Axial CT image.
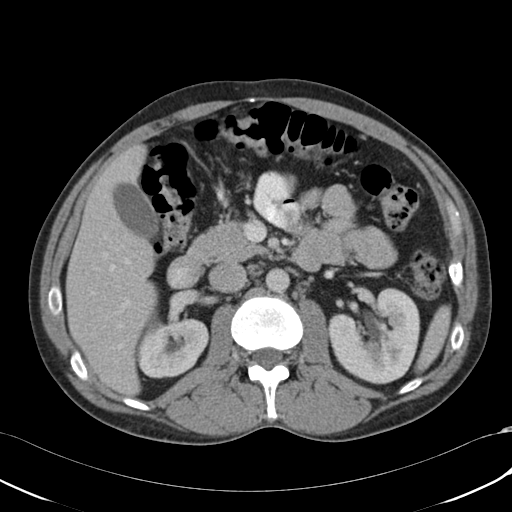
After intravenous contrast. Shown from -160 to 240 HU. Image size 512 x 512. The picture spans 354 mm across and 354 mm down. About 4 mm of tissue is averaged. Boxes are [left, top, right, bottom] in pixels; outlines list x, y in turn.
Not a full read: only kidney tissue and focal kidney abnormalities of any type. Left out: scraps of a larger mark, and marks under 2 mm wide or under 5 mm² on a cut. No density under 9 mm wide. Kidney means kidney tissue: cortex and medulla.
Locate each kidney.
Right kidney tissue: outline [186, 320, 194, 320, 202, 323, 208, 331, 208, 343, 200, 354, 196, 363, 191, 368, 185, 372, 182, 372, 178, 376, 156, 378, 147, 375, 140, 366, 139, 356, 141, 344, 147, 334, 152, 329, 157, 327, 169, 327, 177, 325]. Left kidney tissue: outline [384, 289, 397, 289, 407, 295, 415, 304, 419, 313, 419, 337, 412, 365, 405, 374, 402, 377, 397, 378, 393, 382, 377, 384, 356, 377, 350, 374, 342, 367, 333, 350, 332, 342, 329, 339, 329, 326, 332, 318, 338, 315, 350, 317, 354, 321, 355, 330, 357, 332, 358, 338, 363, 344, 365, 345, 367, 343, 377, 343, 378, 347, 381, 347, 381, 338, 384, 332, 391, 331, 394, 328, 394, 327, 389, 324, 390, 318, 383, 317, 379, 311, 378, 297], cut through its interpolar region.
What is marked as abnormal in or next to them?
No focal abnormality is marked in either kidney on this image.